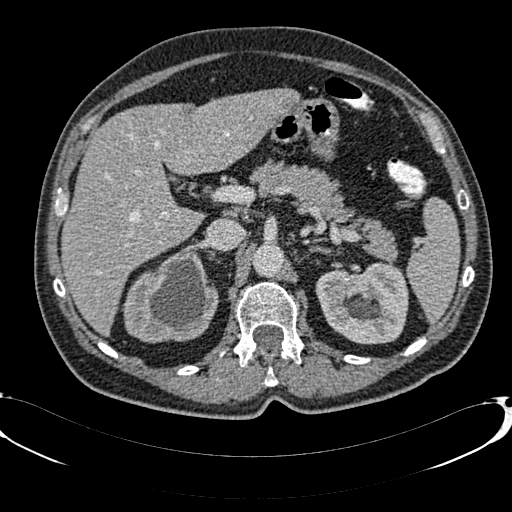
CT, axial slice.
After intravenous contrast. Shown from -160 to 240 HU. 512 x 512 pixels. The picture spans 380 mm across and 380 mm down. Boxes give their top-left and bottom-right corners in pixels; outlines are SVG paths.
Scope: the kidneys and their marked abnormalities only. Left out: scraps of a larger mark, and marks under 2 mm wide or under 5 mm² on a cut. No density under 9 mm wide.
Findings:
Right kidney tissue: outline M142 274H151L154 276L153 291L151 292L149 298L151 310L161 322L168 324L178 325L195 323L202 316L203 309L206 304L207 288L209 291L210 289L218 294V305L213 315V318L211 319L205 331L198 338L190 339L186 342L166 341L149 343L136 339L133 336L128 330L126 317L124 313L126 301L131 287Z. Left kidney tissue: outline M372 264L392 265L393 267L399 269L402 272L404 281L406 282L408 294L406 325L404 326L403 333L395 341L386 342L383 344H358L357 342H354L346 338L343 334L338 333L329 325L325 315L323 314L321 303L319 302L316 293V286L319 278L325 274H328L329 272L342 271L350 275H360L363 274L366 268Z.
No focal abnormality is recorded in either kidney on this cut.